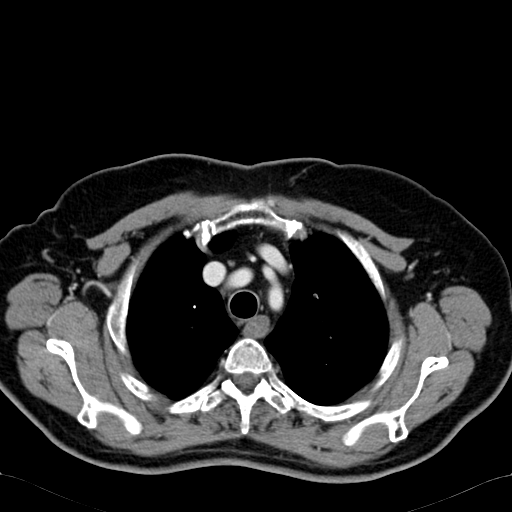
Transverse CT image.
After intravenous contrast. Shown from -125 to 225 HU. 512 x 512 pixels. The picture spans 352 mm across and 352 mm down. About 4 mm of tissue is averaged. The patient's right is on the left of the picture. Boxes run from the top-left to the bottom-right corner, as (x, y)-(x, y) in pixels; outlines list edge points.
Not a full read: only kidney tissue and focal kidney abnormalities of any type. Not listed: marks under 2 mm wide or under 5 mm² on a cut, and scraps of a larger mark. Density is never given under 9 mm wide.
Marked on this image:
This slice is about 22 cm above the level of the kidney and shows no kidney.